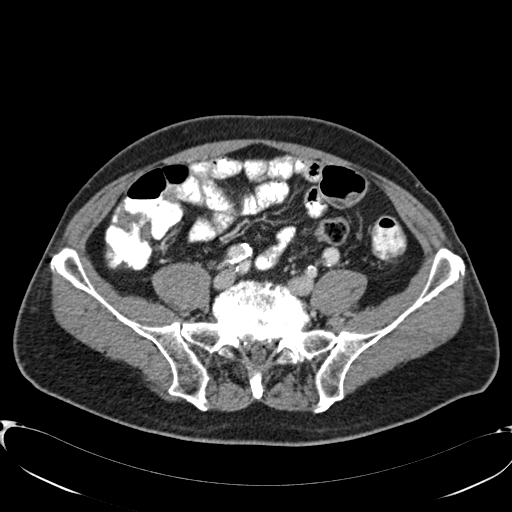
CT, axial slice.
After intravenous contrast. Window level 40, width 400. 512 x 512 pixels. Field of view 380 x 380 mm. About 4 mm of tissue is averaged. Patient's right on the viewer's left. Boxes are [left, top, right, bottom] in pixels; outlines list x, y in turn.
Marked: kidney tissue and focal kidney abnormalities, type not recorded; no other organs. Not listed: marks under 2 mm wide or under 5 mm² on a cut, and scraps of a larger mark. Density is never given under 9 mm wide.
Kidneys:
The slice lies below the level of the kidney, by roughly 7 cm; no kidney tissue is cut.